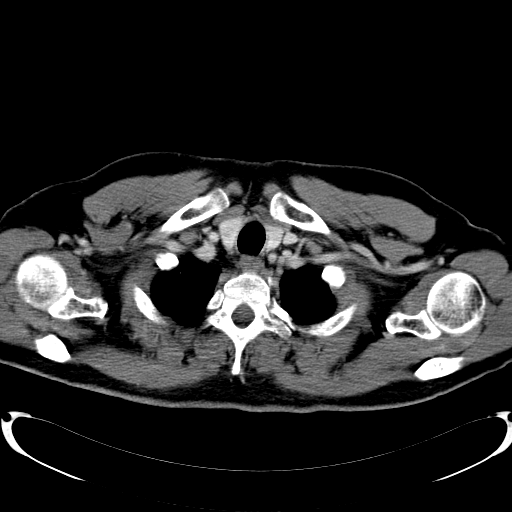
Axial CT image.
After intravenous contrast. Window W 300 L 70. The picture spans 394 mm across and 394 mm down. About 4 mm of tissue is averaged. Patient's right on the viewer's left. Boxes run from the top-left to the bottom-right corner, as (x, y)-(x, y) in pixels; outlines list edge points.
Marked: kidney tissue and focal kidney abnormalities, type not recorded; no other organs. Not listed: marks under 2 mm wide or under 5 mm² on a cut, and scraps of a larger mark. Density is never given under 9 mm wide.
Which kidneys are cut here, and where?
This slice is roughly 25 cm above the level of the kidneys and shows no kidney.
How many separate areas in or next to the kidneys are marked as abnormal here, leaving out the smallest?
None.